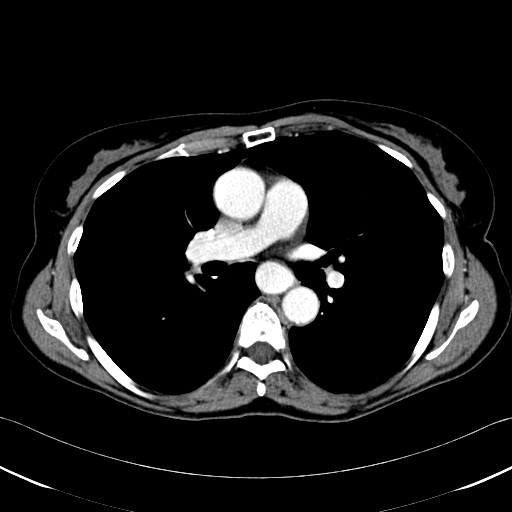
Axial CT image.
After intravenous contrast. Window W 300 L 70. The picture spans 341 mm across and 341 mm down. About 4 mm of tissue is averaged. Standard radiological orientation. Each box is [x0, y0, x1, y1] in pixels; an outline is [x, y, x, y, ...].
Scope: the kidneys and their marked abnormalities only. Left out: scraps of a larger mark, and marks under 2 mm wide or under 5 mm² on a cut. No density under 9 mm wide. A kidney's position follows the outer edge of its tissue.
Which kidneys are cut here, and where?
No kidney is on this slice, which lies about 11 cm above the level of the kidneys.
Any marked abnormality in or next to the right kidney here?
No.
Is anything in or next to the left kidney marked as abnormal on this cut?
No.